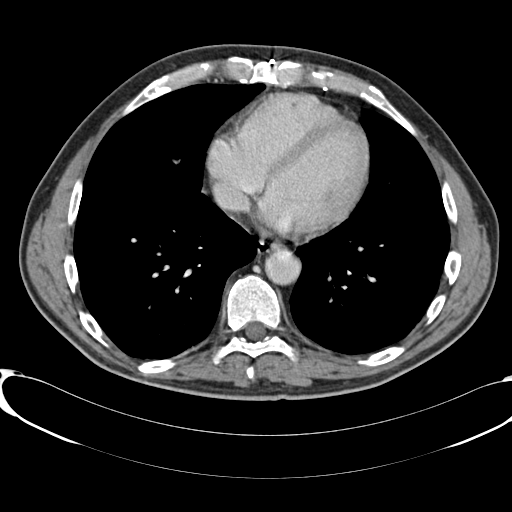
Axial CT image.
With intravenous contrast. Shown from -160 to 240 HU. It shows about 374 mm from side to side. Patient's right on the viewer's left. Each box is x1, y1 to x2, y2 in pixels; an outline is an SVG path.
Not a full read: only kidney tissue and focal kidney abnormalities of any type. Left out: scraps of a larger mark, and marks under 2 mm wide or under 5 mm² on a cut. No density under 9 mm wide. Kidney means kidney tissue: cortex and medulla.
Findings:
The slice lies above the level of the kidneys, by roughly 8 cm; no kidney tissue is cut.